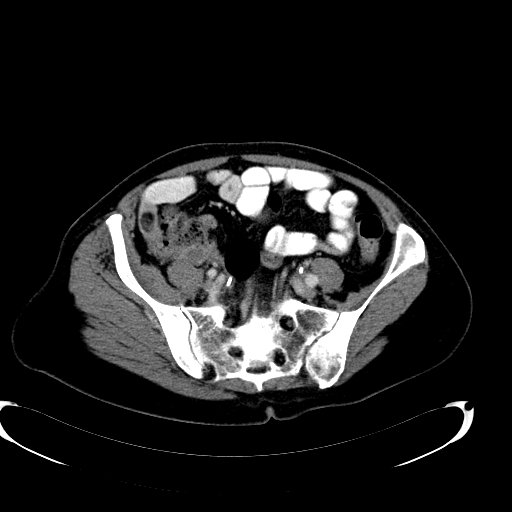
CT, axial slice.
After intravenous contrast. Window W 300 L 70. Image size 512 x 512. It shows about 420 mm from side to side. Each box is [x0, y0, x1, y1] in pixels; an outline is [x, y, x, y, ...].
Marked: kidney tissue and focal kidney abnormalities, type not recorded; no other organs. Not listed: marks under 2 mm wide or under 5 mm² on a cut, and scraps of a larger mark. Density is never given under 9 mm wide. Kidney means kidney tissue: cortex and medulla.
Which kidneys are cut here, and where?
The slice lies below the level of the kidneys, by roughly 9 cm; no kidney tissue is cut.
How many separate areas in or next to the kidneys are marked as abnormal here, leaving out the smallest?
None.